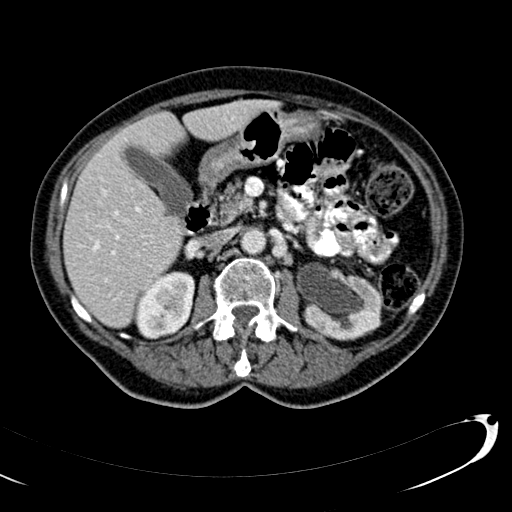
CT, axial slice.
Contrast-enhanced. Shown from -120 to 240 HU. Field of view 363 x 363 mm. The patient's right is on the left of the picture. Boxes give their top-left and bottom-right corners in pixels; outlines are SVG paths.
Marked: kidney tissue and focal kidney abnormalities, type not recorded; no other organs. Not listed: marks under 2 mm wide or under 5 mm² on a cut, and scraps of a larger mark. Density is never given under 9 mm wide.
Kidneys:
Right kidney x1=135 y1=270 x2=197 y2=341; the slice crosses its upper pole. Left kidney tissue: x1=303 y1=274 x2=384 y2=342; the slice crosses its interpolar region.
No focal abnormality is marked in either kidney on this image.